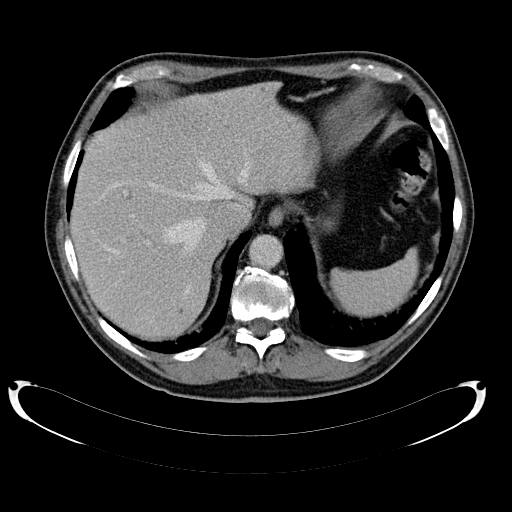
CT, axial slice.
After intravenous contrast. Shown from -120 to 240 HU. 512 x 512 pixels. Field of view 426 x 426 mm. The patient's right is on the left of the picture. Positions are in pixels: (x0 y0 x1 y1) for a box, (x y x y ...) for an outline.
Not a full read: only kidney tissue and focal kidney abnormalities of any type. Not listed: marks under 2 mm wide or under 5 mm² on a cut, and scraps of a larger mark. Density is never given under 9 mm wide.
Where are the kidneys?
The slice lies above the level of the kidneys, by roughly 3 cm; no kidney tissue is cut.
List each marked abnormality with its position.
None.